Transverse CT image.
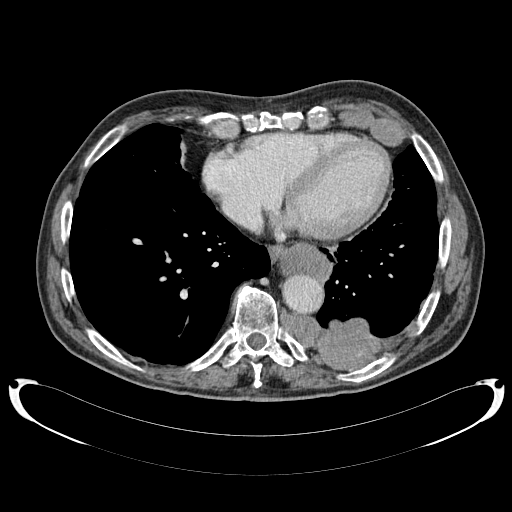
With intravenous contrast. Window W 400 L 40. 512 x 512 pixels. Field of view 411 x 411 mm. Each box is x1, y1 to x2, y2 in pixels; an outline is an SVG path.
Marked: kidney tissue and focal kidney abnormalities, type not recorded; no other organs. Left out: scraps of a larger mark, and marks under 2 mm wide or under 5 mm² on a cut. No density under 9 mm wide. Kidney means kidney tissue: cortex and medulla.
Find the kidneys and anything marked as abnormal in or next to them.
No kidney is on this slice, which lies about 8 cm above the level of the kidneys.